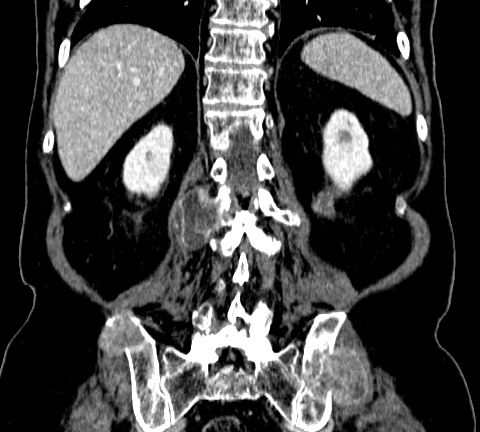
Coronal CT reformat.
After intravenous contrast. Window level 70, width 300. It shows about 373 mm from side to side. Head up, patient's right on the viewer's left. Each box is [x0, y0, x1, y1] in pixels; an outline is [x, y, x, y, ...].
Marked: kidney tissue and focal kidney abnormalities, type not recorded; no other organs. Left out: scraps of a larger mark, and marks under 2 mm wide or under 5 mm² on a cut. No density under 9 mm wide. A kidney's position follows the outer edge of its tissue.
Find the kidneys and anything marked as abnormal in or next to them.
Right kidney tissue: outline [157, 125, 169, 126, 173, 133, 169, 168, 167, 175, 164, 179, 163, 185, 156, 195, 154, 197, 147, 197, 146, 204, 138, 205, 136, 204, 136, 198, 133, 196, 133, 193, 124, 185, 123, 174, 125, 158, 143, 138, 144, 135]. Left kidney tissue: outline [339, 108, 353, 112, 358, 118, 360, 124, 366, 131, 369, 141, 369, 153, 373, 161, 371, 169, 366, 174, 362, 174, 357, 179, 357, 181, 354, 183, 354, 187, 348, 187, 345, 191, 339, 191, 335, 187, 334, 179, 331, 177, 330, 174, 326, 173, 324, 169, 324, 156, 322, 154, 324, 130, 327, 128, 327, 123, 331, 114].
2.4 x 2.0 cm lesion of the left kidney, at [310, 190, 336, 221]; separate from the kidney tissue on this cut, joined to it elsewhere; attenuation near 50 HU.
No lesion is recorded in the right kidney on this cut.